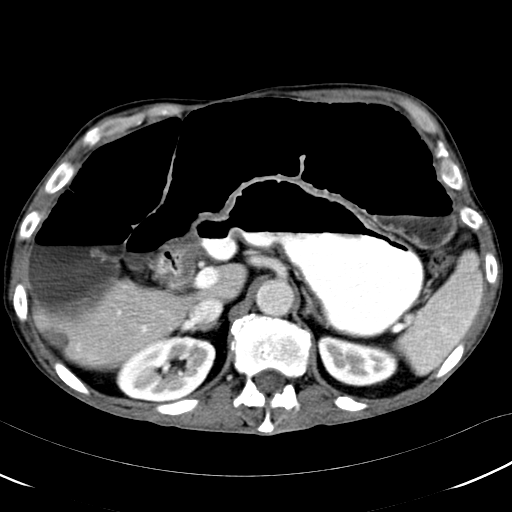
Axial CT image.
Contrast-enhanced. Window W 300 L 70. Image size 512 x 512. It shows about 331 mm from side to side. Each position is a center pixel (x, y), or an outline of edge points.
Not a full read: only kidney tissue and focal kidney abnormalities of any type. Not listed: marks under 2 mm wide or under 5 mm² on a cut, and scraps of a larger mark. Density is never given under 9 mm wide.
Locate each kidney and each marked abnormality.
Right kidney tissue: outline (172, 338) (191, 338) (198, 341) (206, 342) (215, 351) (215, 360) (211, 366) (211, 370) (207, 374) (200, 386) (182, 397) (181, 399) (174, 399) (171, 401) (149, 401) (146, 399) (131, 397) (125, 394) (121, 390) (117, 381) (119, 372) (125, 362) (133, 356) (141, 353) (145, 349). Left kidney tissue: outline (325, 338) (332, 338) (337, 341) (348, 341) (381, 352) (387, 355) (393, 361) (395, 365) (394, 371) (387, 378) (383, 379) (380, 382) (375, 382) (372, 384) (346, 384) (340, 382) (331, 375) (321, 359) (319, 353) (319, 345) (320, 341); the slice crosses its upper pole.
No lesion is recorded in either kidney on this cut.